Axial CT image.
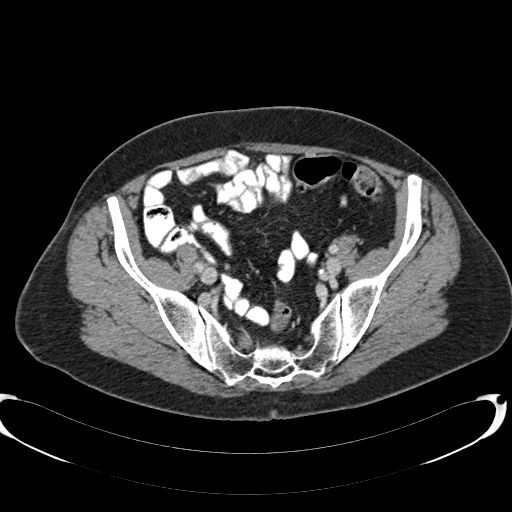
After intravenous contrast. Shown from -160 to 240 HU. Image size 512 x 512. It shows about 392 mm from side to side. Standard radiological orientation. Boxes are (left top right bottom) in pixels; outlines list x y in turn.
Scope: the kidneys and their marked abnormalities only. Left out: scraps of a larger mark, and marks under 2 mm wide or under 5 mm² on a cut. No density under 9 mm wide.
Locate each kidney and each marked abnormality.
No kidney is on this slice, which lies roughly 9 cm below the level of the kidneys.